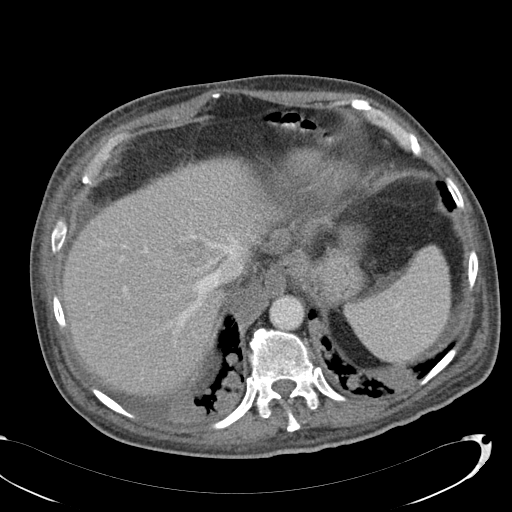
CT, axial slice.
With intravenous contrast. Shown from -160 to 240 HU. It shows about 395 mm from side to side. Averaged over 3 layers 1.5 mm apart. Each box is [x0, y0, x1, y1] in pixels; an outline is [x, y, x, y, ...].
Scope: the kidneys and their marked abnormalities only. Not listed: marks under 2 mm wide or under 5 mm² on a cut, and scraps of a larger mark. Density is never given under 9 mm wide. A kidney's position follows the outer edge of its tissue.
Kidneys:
The slice lies above the level of the kidneys, by about 3 cm; no kidney tissue is cut.